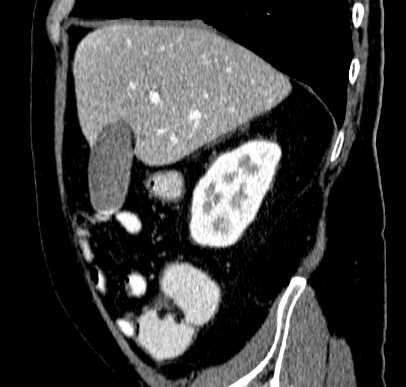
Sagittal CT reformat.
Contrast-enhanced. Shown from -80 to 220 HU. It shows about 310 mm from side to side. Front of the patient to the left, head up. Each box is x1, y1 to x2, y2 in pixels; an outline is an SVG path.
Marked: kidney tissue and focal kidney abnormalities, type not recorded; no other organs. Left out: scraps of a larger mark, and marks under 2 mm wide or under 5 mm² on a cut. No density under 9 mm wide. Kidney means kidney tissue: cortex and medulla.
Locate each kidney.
The right renal parenchyma is at x1=188 y1=137 x2=283 y2=249.
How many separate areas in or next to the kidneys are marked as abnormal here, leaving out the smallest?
None.
The right kidney shows no marked focal lesion here.